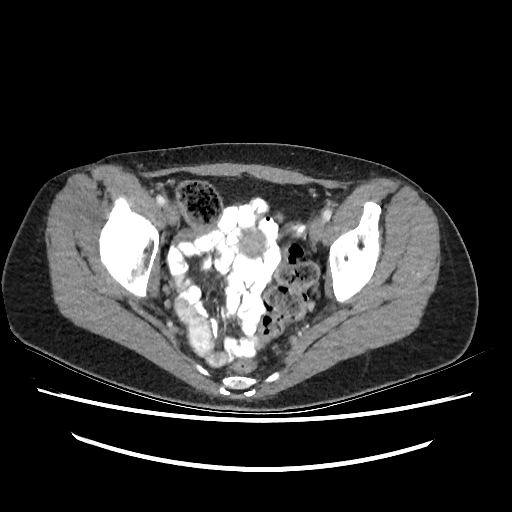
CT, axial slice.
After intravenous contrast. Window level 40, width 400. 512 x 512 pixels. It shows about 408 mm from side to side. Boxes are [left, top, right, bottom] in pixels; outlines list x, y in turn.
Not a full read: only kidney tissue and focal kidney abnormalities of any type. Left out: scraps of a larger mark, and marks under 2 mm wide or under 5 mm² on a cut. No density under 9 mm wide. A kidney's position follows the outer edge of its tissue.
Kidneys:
The slice lies below the level of the kidneys, by roughly 16 cm; no kidney tissue is cut.